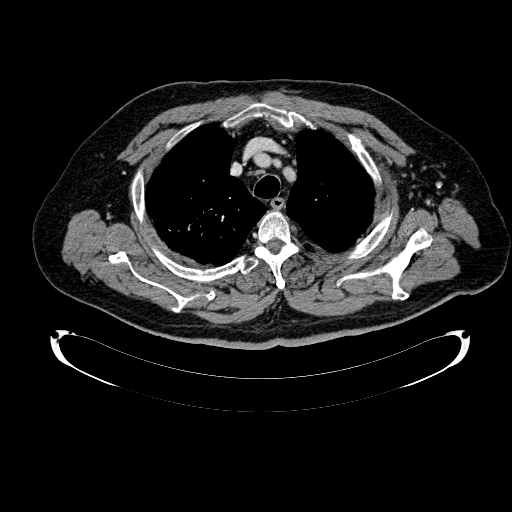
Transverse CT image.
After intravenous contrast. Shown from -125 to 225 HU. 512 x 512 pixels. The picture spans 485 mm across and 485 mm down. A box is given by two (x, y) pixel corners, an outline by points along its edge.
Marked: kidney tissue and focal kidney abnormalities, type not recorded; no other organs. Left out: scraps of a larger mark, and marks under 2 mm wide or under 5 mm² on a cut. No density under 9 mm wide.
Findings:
The slice lies above the level of the kidneys, by roughly 22 cm; no kidney tissue is cut.